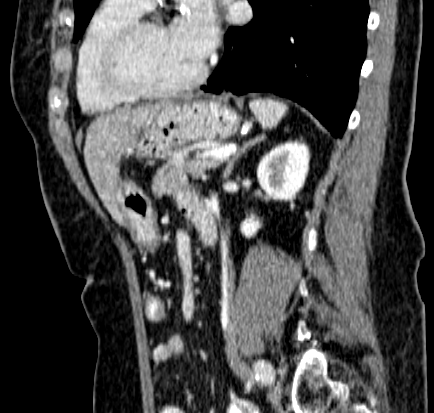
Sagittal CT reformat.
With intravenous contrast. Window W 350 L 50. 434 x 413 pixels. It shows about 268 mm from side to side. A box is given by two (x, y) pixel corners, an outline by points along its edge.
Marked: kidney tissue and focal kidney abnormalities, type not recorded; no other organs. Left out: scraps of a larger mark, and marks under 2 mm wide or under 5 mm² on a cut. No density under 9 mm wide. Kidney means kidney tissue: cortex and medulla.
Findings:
Left kidney tissue: in two parts, outline (247, 216) (258, 216) (263, 222) (262, 227) (254, 236) (244, 236) (242, 233) (242, 222) and outline (290, 141) (300, 141) (308, 149) (308, 154) (310, 156) (310, 162) (308, 165) (308, 174) (306, 177) (305, 184) (298, 191) (298, 194) (286, 202) (277, 202) (274, 199) (271, 199) (261, 189) (258, 180) (258, 165) (269, 151) (272, 151) (277, 146) (280, 146) (284, 143) (288, 143).
No focal abnormality is marked in the left kidney on this image.